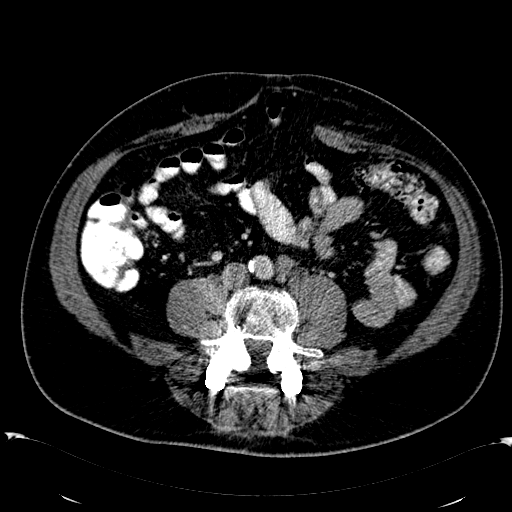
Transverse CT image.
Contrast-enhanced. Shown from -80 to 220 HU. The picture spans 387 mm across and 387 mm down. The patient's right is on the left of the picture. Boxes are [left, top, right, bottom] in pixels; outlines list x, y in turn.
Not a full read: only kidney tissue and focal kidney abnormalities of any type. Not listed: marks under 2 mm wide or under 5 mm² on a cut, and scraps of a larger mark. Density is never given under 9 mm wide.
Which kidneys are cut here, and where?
No kidney is on this slice, which lies about 3 cm below the level of the kidneys.
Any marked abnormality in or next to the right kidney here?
No.
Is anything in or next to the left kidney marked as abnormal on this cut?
No.